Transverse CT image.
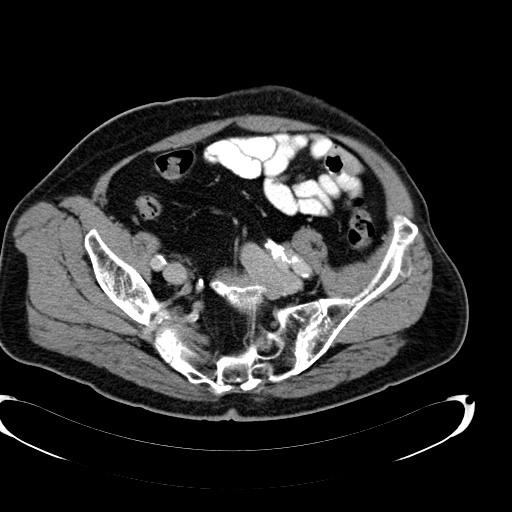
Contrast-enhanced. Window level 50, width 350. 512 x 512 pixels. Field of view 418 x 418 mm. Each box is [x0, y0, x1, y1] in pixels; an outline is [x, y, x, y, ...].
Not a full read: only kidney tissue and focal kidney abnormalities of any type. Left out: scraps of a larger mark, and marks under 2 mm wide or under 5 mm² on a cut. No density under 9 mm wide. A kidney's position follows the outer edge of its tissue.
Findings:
No kidney is on this slice, which lies roughly 9 cm below the level of the kidneys.